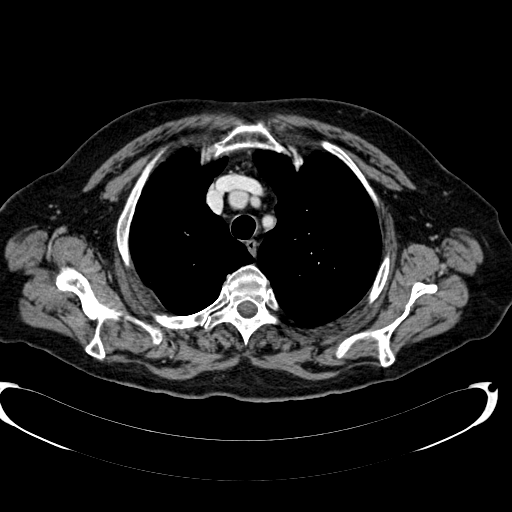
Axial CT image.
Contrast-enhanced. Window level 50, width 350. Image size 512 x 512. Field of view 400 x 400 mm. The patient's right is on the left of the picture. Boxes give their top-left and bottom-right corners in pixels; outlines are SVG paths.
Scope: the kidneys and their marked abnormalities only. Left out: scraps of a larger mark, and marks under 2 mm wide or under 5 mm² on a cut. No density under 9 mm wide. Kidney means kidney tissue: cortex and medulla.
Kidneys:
No kidney is on this slice, which lies about 25 cm above the level of the kidneys.